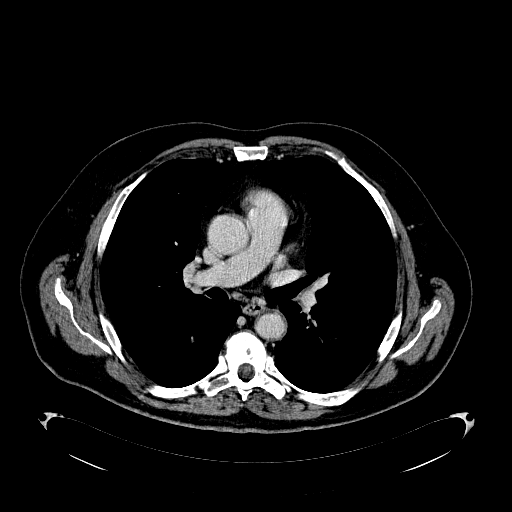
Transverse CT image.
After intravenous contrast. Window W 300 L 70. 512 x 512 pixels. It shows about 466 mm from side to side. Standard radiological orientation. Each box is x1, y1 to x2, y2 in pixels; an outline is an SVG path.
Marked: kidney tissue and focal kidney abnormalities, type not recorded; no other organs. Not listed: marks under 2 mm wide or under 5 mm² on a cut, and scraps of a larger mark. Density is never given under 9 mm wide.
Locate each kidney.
This slice is roughly 18 cm above the level of the kidneys and shows no kidney.
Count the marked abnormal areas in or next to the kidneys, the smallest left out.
None.